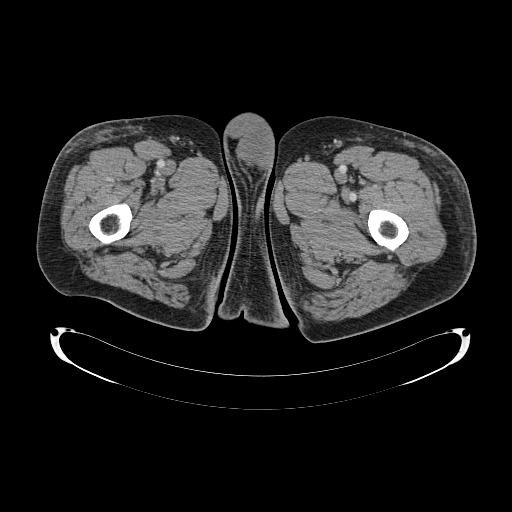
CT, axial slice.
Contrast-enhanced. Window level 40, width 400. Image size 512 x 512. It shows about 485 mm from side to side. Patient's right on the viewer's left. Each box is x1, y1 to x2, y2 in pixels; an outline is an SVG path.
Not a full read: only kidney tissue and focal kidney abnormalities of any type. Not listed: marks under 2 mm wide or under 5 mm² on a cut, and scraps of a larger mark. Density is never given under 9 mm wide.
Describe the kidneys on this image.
The slice lies below the level of the kidneys, by about 25 cm; no kidney tissue is cut.